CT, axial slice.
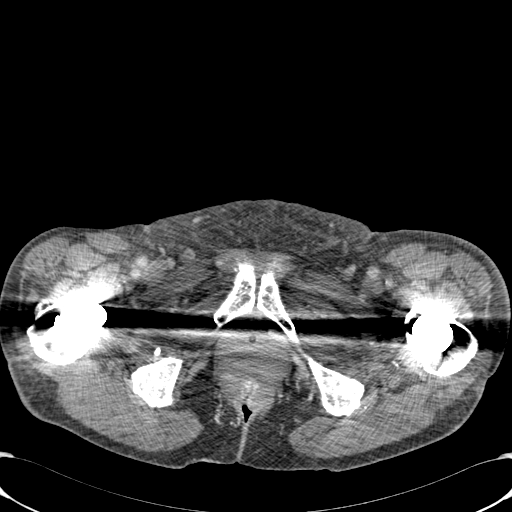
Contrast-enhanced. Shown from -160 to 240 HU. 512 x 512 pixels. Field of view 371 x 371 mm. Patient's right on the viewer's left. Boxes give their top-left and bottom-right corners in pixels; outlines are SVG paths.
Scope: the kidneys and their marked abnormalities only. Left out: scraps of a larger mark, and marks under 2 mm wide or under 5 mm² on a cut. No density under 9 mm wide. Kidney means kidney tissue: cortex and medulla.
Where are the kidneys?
No kidney is on this slice, which lies about 19 cm below the level of the kidneys.
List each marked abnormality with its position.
None.